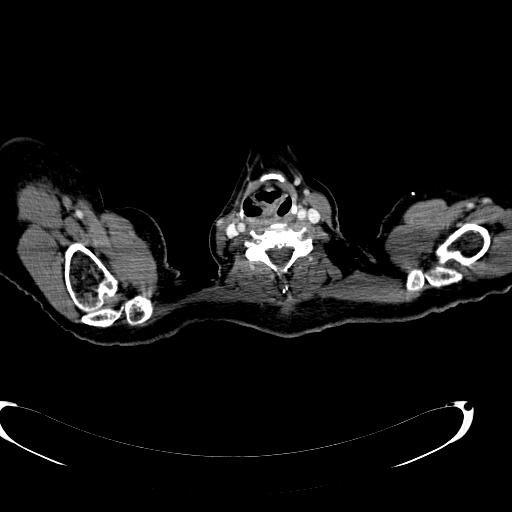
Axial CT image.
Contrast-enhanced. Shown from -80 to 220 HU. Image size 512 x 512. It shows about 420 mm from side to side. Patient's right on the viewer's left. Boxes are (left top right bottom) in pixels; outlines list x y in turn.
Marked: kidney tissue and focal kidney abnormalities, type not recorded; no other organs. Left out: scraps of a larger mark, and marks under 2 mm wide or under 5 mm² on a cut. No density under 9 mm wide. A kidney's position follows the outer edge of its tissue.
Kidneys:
No kidney is on this slice, which lies about 28 cm above the level of the kidneys.